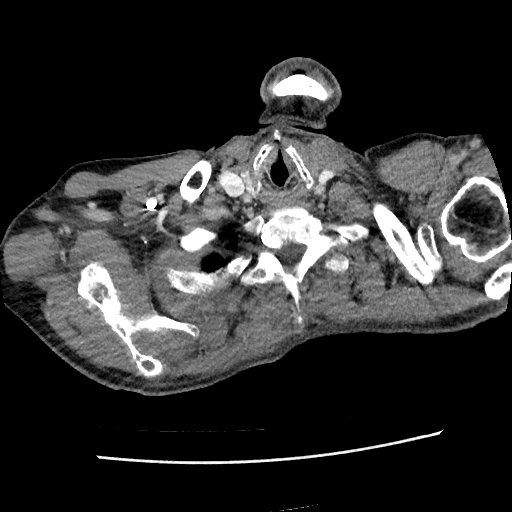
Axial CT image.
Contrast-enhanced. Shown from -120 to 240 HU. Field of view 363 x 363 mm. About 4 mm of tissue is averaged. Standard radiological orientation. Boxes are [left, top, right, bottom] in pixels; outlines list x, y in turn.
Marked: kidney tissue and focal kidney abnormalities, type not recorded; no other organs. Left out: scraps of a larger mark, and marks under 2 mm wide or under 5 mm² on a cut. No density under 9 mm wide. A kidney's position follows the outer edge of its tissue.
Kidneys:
No kidney is on this slice, which lies about 22 cm above the level of the kidneys.